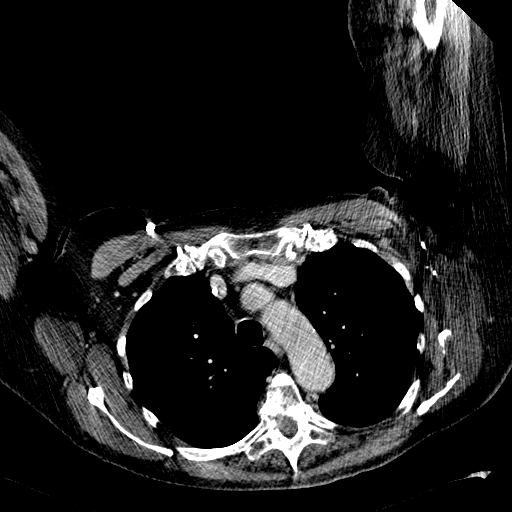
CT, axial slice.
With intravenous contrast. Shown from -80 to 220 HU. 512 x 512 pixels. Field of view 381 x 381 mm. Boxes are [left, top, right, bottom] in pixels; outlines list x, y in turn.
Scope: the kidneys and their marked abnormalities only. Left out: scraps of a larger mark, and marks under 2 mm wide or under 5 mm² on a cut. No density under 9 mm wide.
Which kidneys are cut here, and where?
This slice is roughly 16 cm above the level of the kidneys and shows no kidney.
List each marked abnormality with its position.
None.